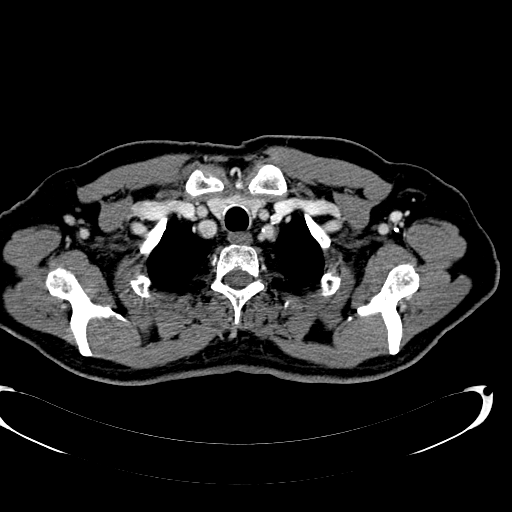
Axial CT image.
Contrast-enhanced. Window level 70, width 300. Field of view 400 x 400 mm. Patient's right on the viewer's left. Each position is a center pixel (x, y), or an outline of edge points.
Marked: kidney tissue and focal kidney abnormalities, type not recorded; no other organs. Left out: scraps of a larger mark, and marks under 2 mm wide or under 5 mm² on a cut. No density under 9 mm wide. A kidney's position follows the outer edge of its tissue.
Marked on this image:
The slice lies above the level of the kidney, by roughly 28 cm; no kidney tissue is cut.